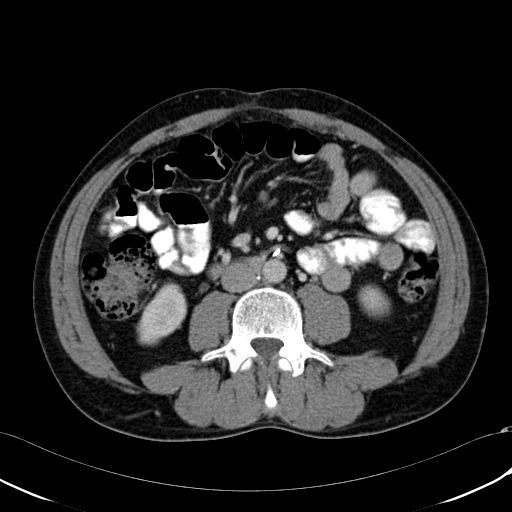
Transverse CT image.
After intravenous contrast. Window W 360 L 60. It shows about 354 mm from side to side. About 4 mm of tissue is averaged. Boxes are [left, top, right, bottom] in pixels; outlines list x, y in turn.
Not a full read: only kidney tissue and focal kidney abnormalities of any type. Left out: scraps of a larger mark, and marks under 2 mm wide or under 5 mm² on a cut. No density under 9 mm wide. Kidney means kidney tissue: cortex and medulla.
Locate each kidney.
Right kidney tissue: [137, 283, 187, 344], at the level of its lower pole. The left renal parenchyma is at [359, 285, 389, 316], cut through its lower pole.
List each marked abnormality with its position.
No focal abnormality is marked in either kidney on this image.